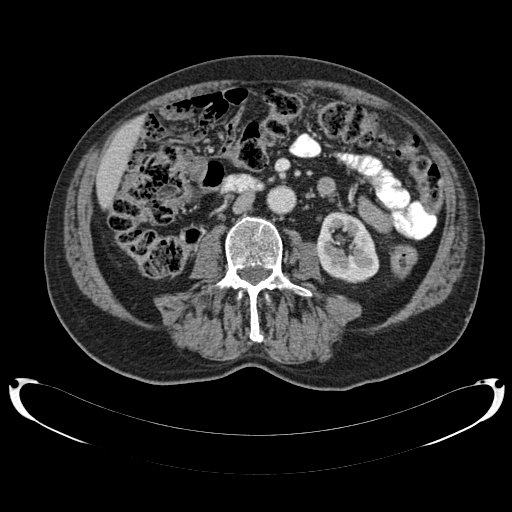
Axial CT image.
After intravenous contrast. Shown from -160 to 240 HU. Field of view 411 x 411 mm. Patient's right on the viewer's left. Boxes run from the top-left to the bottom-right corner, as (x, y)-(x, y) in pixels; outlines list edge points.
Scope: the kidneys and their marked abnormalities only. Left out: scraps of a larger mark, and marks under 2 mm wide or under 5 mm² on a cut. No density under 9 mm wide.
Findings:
No right kidney on this image. The left renal parenchyma is at (315, 211)-(381, 285).
No focal abnormality is marked in the left kidney on this image.